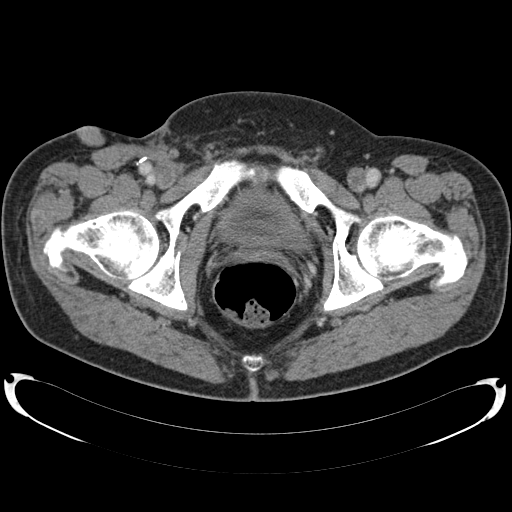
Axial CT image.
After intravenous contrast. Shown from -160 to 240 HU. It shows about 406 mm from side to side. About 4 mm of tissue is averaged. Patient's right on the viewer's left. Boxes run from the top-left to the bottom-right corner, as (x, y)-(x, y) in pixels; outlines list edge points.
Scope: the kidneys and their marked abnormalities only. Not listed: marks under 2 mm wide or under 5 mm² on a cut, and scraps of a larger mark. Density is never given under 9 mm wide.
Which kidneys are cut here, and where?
This slice is about 19 cm below the level of the kidneys and shows no kidney.
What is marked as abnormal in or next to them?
None.